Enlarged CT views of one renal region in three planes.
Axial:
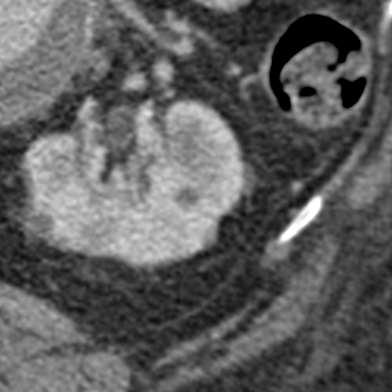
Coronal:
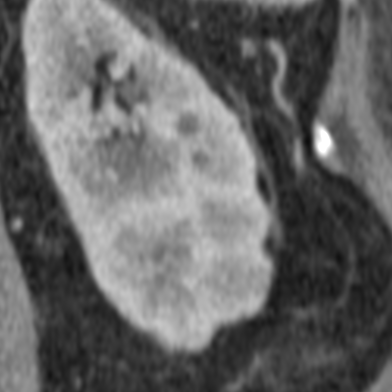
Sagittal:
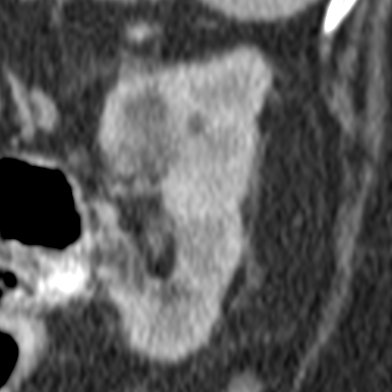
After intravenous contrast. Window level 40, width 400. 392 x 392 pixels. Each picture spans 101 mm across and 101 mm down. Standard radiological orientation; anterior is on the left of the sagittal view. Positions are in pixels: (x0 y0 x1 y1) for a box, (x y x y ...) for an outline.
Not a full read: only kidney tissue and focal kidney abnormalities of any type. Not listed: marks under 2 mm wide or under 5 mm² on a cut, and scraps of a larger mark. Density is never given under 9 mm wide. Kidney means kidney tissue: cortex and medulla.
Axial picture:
Left kidney tissue: (20 95 250 269), cut through its interpolar region.
- Abnormality of the left kidney, medial part, 0.6 x 0.6 cm, at (28 210 56 236).
- Abnormality of the left kidney, lateral part, 0.6 x 0.5 cm, at (172 185 201 208).
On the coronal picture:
Left kidney tissue: (20 0 278 358).
Left renal abnormality, at (83 181 104 194); smaller than 5 mm in this plane.
The left kidney has an abnormality of 0.6 x 0.5 cm, lateral interpolar region, at (173 113 201 135).
Left renal abnormality, at (191 150 207 164); smaller than 5 mm in this plane.
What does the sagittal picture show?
Left kidney tissue: outline (234 50 259 52 267 62 272 75 260 117 259 155 244 212 246 252 221 302 218 319 210 340 197 354 189 355 176 366 157 365 137 354 127 341 119 313 109 300 106 286 112 284 123 289 134 290 138 287 137 278 144 277 153 284 168 288 178 266 178 237 168 224 162 195 150 180 123 181 116 178 106 166 99 142 100 122 107 98 124 76 141 74 147 64 206 61 220 53).
- Abnormality of the left kidney, anterior lower pole, 1.4 x 1.1 cm, at (98 237 146 292).
- 0.6 x 0.4 cm abnormality of the left kidney, anterior part, at (119 59 147 77).
- The left kidney has an abnormality of 1.2 x 1.0 cm, anterior part, at (121 79 168 123).
- Abnormality of the left kidney, at (186 113 207 135); smaller than 5 mm in this plane.
The abnormality at (172 185 201 208) (axial), (173 113 201 135) (coronal) and (186 113 207 135) (sagittal) is one and the same: left kidney, lateral interpolar region, 6 mm wide, 5 mm deep and 5 mm tall on these cuts.